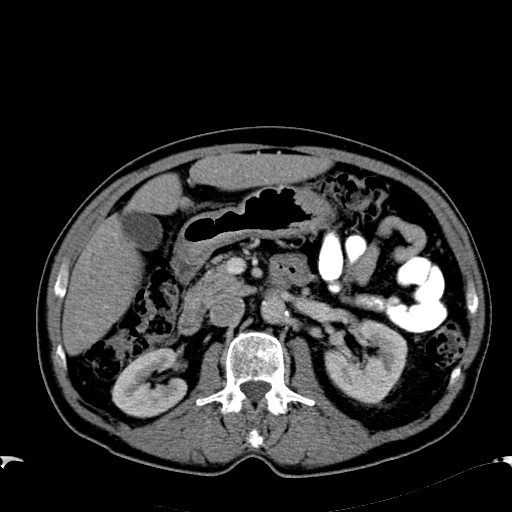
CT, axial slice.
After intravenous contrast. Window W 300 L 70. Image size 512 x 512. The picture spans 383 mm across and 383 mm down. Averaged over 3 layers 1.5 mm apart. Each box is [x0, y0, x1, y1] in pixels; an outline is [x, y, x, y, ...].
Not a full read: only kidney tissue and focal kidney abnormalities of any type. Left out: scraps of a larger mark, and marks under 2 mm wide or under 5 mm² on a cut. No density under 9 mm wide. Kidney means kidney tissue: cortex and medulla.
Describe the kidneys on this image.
Right kidney tissue: outline [161, 349, 174, 349, 172, 352, 176, 356, 175, 362, 168, 369, 162, 368, 154, 370, 149, 373, 144, 380, 144, 383, 149, 388, 158, 388, 163, 387, 170, 380, 181, 379, 187, 386, 187, 392, 185, 396, 176, 405, 155, 416, 138, 417, 128, 415, 118, 408, 116, 403, 114, 402, 112, 397, 113, 386, 115, 386, 122, 373, 131, 363, 149, 353]. Left kidney tissue: outline [362, 321, 370, 321, 383, 324, 400, 334, 407, 345, 406, 361, 400, 377, 387, 396, 378, 402, 361, 401, 346, 393, 335, 384, 326, 366, 326, 356, 331, 351, 340, 351, 346, 357, 348, 364, 349, 360, 354, 364, 364, 367, 369, 362, 370, 359, 376, 359, 378, 357, 381, 352, 375, 346, 370, 344, 360, 334, 360, 324], cut through its mid portion.
No focal abnormality is marked in either kidney on this image.